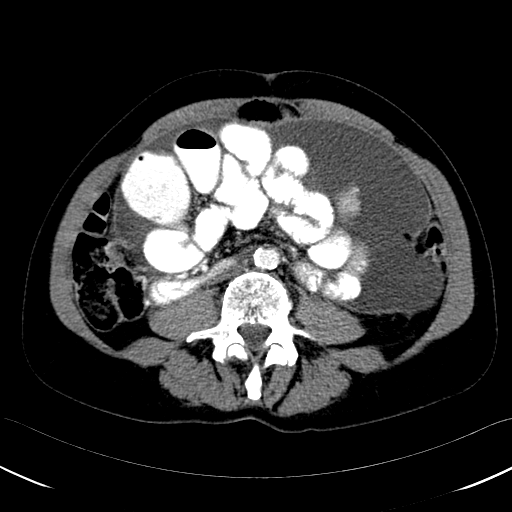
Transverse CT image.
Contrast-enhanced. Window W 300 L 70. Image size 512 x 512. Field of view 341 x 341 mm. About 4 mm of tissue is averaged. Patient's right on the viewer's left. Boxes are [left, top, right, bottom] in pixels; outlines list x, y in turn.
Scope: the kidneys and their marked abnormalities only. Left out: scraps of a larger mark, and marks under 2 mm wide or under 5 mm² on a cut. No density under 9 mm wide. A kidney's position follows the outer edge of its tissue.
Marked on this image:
This slice is less than 3 cm below the level of the kidneys and shows no kidney.